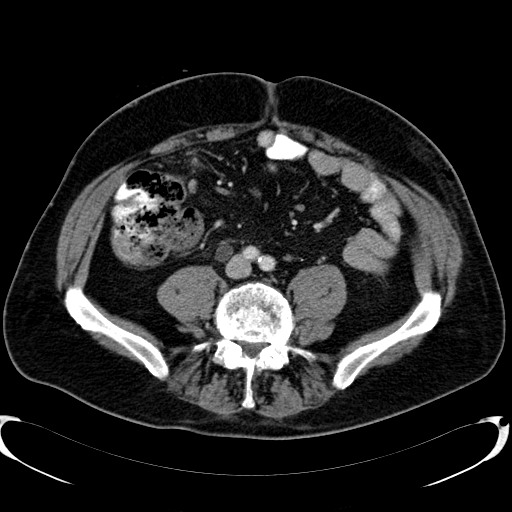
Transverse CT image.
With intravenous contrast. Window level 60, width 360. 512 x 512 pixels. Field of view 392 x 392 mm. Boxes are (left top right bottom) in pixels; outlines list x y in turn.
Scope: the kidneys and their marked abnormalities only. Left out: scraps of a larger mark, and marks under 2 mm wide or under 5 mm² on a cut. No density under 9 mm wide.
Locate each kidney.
No kidney is on this slice, which lies less than 3 cm below the level of the kidneys.
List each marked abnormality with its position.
None.